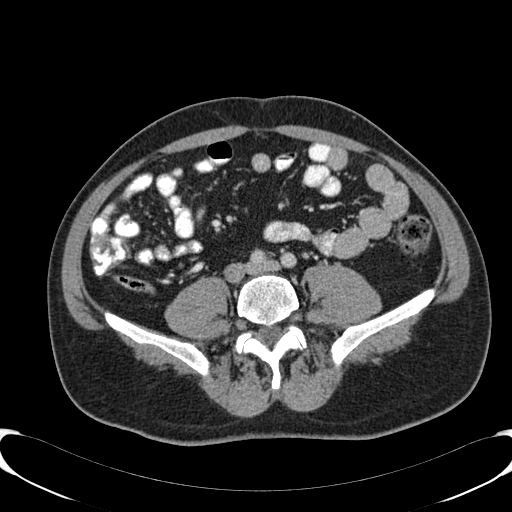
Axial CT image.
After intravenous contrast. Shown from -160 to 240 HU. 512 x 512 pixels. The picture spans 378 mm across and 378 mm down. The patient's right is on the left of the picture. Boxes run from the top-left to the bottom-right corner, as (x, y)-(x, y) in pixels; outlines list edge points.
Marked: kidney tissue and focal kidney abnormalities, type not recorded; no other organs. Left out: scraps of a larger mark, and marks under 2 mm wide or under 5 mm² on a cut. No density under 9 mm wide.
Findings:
The slice lies below the level of the kidney, by less than 3 cm; no kidney tissue is cut.